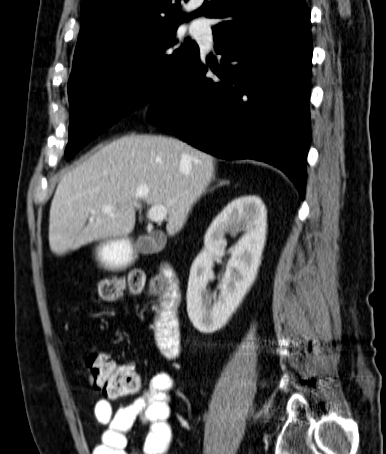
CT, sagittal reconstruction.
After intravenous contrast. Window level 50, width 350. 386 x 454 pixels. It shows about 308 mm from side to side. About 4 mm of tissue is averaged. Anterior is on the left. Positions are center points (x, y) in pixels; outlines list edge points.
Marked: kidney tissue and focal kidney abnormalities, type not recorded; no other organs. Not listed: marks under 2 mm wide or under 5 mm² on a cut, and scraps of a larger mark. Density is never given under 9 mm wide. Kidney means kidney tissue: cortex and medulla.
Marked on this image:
Right kidney tissue: outline (249, 193) (257, 195) (263, 202) (267, 223) (263, 252) (260, 259) (256, 277) (244, 296) (242, 302) (234, 311) (227, 323) (221, 329) (217, 332) (210, 334) (199, 332) (194, 328) (190, 321) (187, 311) (186, 293) (188, 288) (190, 270) (195, 258) (203, 249) (204, 236) (214, 218) (231, 201).
No focal abnormality is recorded in the right kidney on this cut.